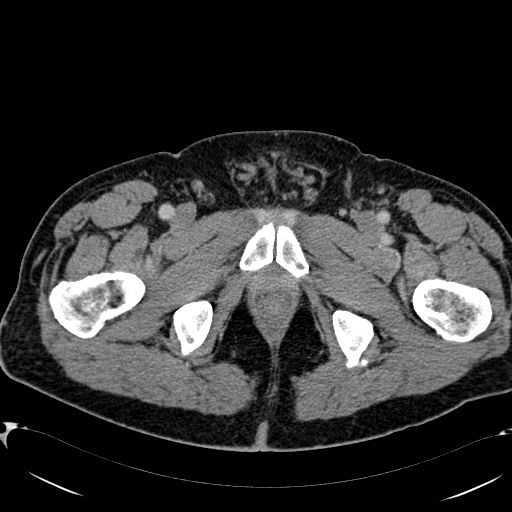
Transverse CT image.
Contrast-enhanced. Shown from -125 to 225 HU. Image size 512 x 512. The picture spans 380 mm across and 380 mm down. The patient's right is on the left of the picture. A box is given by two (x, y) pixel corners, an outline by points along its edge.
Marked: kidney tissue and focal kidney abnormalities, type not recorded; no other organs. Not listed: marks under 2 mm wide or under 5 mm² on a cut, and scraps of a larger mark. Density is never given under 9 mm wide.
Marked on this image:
The slice lies below the level of the kidney, by about 22 cm; no kidney tissue is cut.